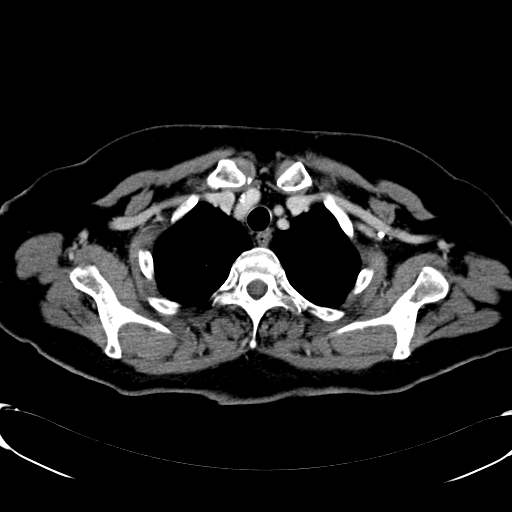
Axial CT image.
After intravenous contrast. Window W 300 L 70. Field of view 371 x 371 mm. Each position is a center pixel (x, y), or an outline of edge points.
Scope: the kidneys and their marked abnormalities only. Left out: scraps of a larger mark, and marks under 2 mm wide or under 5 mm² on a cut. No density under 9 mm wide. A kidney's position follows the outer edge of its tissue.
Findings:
This slice is roughly 21 cm above the level of the kidneys and shows no kidney.